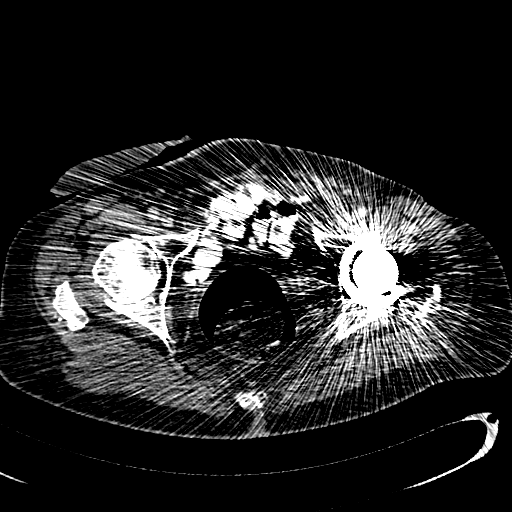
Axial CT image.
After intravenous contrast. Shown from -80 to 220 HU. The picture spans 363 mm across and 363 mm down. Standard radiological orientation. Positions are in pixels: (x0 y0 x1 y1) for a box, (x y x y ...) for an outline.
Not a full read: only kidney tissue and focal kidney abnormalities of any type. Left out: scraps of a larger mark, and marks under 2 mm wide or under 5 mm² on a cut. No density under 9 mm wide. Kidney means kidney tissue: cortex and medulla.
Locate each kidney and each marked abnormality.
No kidney is on this slice, which lies roughly 13 cm below the level of the kidneys.